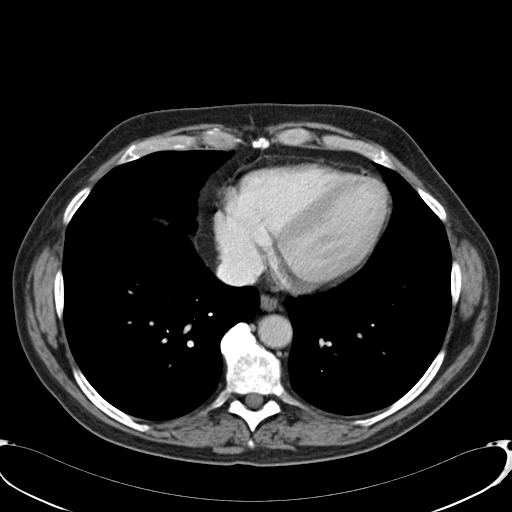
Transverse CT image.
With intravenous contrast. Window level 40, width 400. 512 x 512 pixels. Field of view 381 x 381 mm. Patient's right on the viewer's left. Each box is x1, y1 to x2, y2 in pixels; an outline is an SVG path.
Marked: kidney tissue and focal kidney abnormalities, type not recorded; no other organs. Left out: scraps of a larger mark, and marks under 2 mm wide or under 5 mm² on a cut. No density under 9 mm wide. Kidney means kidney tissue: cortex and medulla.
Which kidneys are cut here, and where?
The slice lies above the level of the kidneys, by about 10 cm; no kidney tissue is cut.
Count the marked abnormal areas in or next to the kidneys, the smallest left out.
None.